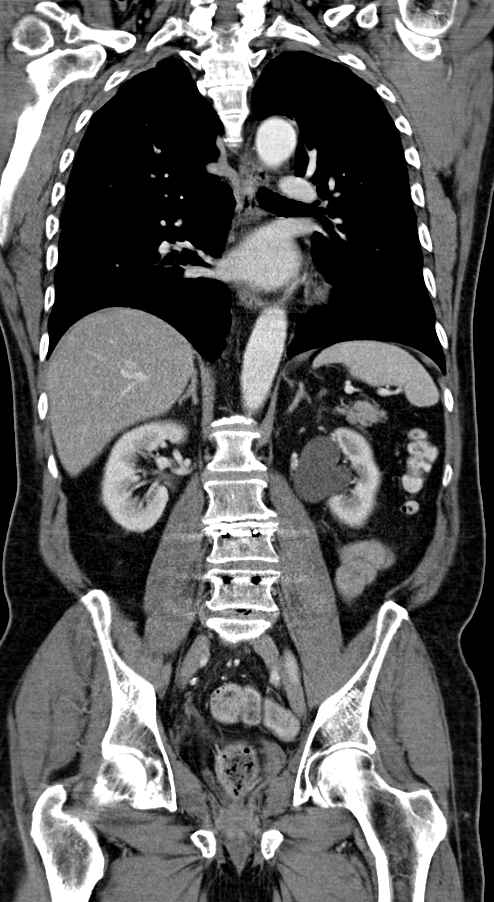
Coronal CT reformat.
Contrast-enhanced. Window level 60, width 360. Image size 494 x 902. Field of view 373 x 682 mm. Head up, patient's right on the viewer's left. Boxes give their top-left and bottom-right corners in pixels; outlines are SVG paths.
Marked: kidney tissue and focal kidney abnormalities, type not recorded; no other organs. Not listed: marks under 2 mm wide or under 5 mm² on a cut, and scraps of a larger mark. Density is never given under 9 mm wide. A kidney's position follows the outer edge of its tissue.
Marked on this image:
Right kidney x1=99 y1=419 x2=189 y2=533. Left kidney tissue: x1=328 y1=426 x2=382 y2=529.
No focal abnormality is marked in either kidney on this image.